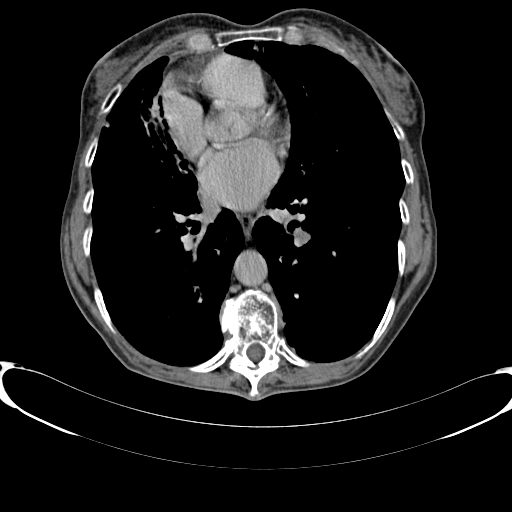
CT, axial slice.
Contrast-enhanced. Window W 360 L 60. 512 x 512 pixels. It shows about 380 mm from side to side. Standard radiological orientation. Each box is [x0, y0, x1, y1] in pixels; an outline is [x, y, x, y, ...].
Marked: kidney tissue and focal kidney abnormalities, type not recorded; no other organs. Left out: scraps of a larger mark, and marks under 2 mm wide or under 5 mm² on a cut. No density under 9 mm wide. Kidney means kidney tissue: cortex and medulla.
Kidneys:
This slice is about 6 cm above the level of the kidneys and shows no kidney.